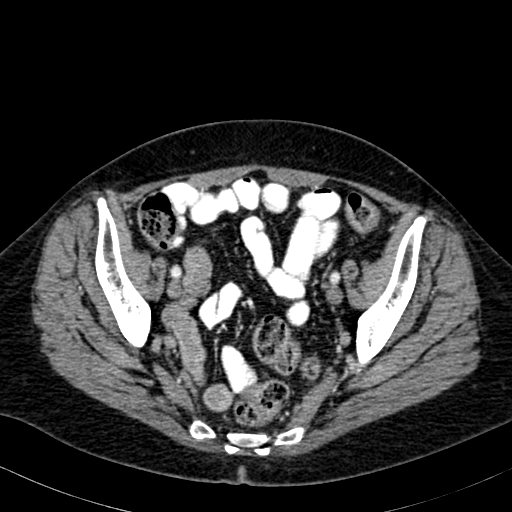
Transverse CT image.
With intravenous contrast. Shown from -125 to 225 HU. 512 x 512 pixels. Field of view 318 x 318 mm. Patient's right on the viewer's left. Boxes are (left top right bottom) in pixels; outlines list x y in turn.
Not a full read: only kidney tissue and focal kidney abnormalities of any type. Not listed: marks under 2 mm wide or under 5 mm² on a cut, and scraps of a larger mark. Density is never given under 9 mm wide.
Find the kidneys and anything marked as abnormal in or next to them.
The slice lies below the level of the kidneys, by about 13 cm; no kidney tissue is cut.